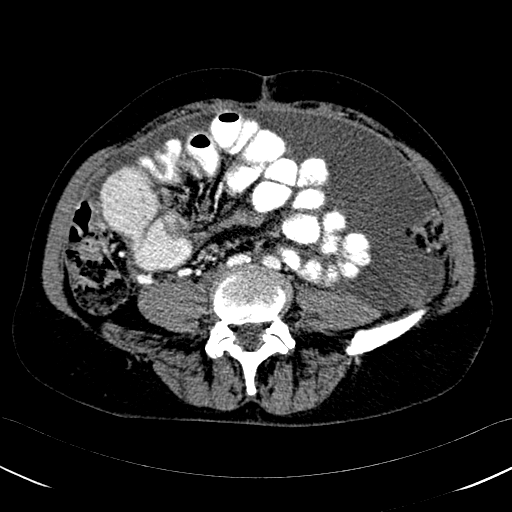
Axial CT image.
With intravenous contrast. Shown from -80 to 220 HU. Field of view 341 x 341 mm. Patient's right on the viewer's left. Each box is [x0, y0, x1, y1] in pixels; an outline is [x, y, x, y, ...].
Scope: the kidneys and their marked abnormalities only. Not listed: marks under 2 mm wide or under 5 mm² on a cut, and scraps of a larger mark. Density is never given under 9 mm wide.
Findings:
The slice lies below the level of the kidneys, by about 4 cm; no kidney tissue is cut.